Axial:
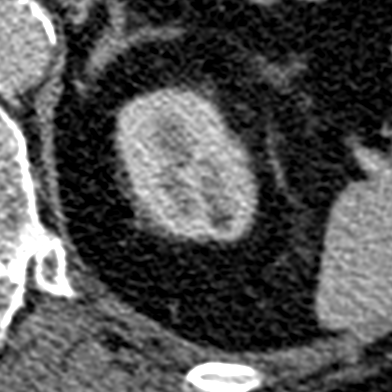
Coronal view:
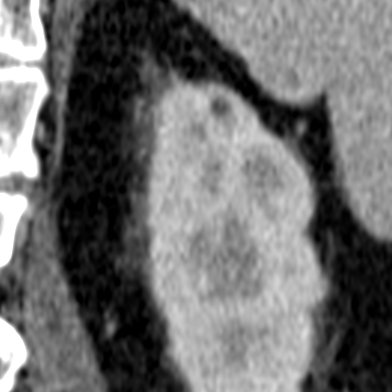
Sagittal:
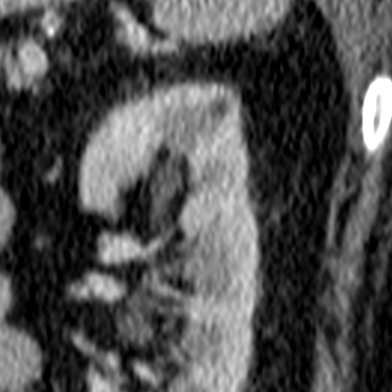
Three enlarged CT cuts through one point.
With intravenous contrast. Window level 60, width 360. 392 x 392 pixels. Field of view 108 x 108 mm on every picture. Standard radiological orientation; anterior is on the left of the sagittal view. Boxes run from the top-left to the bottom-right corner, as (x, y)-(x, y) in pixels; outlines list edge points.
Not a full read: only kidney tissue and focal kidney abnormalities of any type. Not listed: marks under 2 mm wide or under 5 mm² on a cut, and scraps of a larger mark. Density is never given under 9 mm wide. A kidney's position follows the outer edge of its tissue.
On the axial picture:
Left kidney (114, 88)-(259, 245), cut through its upper pole.
- 5 x 5 mm focal abnormality of the left kidney, posterolateral part, at (209, 213)-(230, 231).
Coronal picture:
Left kidney (141, 75)-(333, 391) (cut off by the picture's edge).
6 x 5 mm focal abnormality of the left kidney, upper pole, at (209, 94)-(232, 119).
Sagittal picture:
Left kidney tissue: in two parts, outline (178, 84) (219, 84) (225, 86) (229, 94) (211, 103) (218, 116) (225, 116) (228, 113) (227, 100) (229, 95) (235, 97) (236, 103) (241, 108) (244, 144) (247, 153) (248, 196) (251, 206) (256, 211) (256, 224) (260, 230) (259, 300) (250, 324) (250, 358) (242, 391) (163, 391) (174, 380) (178, 371) (176, 352) (184, 326) (182, 299) (190, 293) (190, 286) (184, 275) (188, 250) (184, 245) (182, 236) (182, 211) (185, 200) (191, 191) (191, 175) (184, 160) (178, 155) (163, 151) (150, 170) (135, 178) (128, 185) (120, 195) (116, 210) (111, 215) (87, 213) (80, 202) (81, 162) (87, 147) (102, 123) (119, 108) (140, 97) and (83, 361)-(130, 391) (partly outside the picture).
The left kidney has a focal abnormality of 6 x 6 mm, posterior upper pole, at (208, 93)-(231, 119).
Axial (209, 213)-(230, 231), coronal (209, 94)-(232, 119) and sagittal (208, 93)-(231, 119) show the same focal abnormality: left kidney, posterolateral upper pole, 5 x 5 x 6 mm (transverse x AP x craniocaudal).